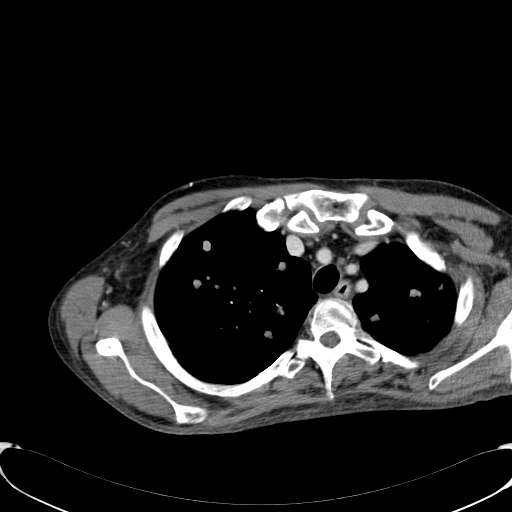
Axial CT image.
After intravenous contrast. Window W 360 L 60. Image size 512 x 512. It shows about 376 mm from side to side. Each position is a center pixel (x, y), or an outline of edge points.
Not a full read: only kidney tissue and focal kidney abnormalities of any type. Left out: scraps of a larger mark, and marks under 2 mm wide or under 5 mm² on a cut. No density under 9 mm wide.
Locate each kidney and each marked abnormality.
The slice lies above the level of the kidneys, by about 22 cm; no kidney tissue is cut.